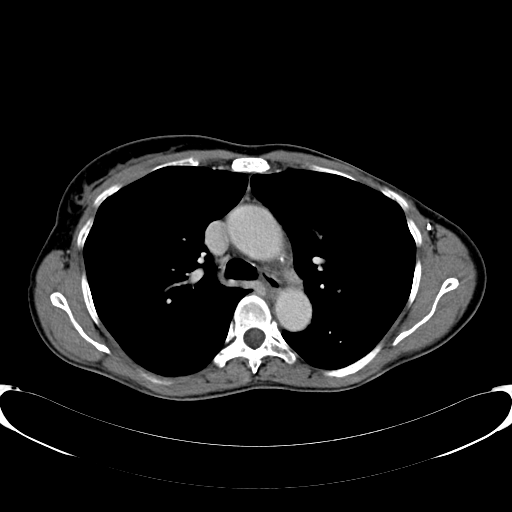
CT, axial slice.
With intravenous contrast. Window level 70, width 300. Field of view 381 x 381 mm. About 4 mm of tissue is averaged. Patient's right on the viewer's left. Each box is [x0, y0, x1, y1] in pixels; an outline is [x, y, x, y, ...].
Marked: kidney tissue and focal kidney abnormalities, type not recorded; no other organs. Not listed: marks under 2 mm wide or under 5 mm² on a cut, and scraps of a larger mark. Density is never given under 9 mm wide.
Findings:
This slice is roughly 15 cm above the level of the kidneys and shows no kidney.